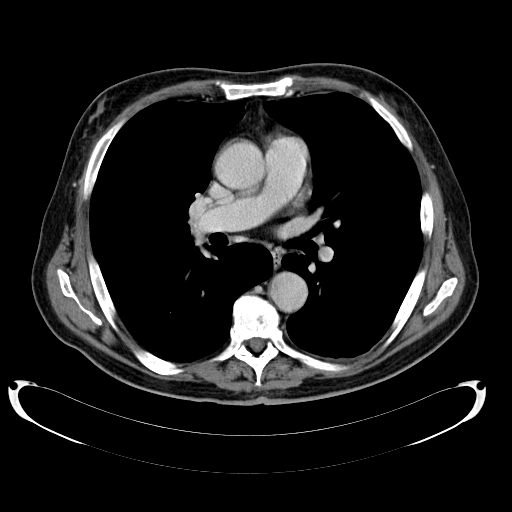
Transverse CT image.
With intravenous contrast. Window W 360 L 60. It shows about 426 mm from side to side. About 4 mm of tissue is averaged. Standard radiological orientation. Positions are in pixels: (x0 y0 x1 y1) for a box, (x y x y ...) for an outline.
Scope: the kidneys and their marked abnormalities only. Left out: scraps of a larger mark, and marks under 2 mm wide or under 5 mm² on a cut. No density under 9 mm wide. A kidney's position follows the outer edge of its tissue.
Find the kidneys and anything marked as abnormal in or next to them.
This slice is about 13 cm above the level of the kidneys and shows no kidney.